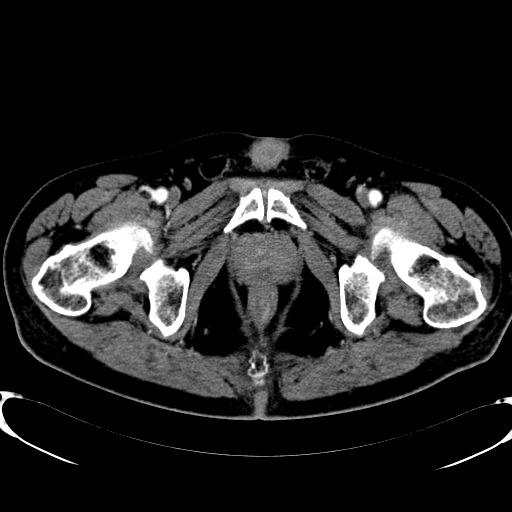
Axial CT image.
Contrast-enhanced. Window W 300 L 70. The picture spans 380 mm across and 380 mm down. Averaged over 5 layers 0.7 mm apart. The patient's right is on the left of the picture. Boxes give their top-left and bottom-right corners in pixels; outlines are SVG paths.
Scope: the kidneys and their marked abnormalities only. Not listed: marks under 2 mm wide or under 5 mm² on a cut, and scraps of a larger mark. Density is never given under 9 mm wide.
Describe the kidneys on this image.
No kidney is on this slice, which lies roughly 22 cm below the level of the kidneys.